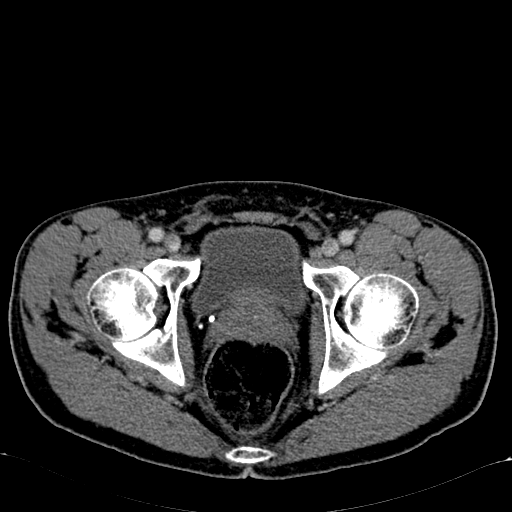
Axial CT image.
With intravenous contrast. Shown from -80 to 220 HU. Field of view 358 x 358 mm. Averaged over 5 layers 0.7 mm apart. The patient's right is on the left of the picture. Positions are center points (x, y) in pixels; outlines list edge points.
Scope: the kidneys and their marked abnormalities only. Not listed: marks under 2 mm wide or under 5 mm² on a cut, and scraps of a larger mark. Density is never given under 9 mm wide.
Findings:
The slice lies below the level of the kidney, by roughly 17 cm; no kidney tissue is cut.